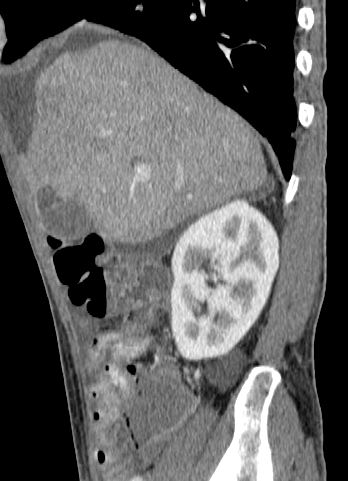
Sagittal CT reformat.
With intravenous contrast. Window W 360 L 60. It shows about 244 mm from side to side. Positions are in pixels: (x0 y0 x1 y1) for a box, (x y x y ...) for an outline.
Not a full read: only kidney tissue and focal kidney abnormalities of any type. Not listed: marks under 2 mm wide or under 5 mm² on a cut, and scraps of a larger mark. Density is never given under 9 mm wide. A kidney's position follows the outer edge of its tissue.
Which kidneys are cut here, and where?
The right renal parenchyma is at (169 197 281 364).
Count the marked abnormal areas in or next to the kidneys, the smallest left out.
None.
No focal abnormality is marked in the right kidney on this image.